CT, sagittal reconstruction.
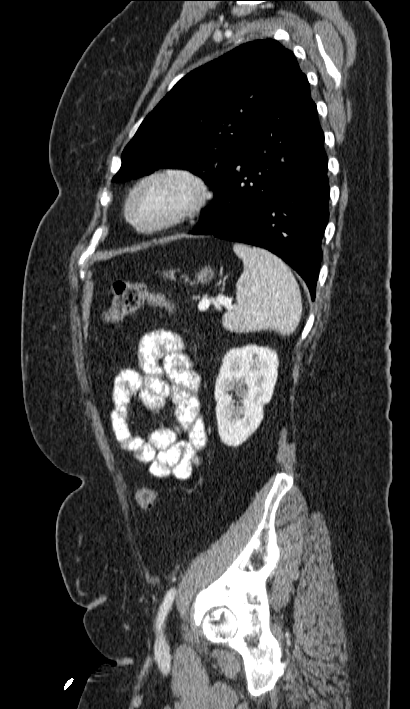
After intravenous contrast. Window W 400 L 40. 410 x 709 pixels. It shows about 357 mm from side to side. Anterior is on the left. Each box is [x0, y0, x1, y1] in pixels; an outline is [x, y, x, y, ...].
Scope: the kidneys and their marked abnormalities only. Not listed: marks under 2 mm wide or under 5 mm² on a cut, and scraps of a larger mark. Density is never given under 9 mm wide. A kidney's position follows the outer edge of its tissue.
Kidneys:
The left renal parenchyma is at [213, 342, 281, 448].
7 by 6 mm abnormality of the left kidney, at [251, 352, 261, 361].